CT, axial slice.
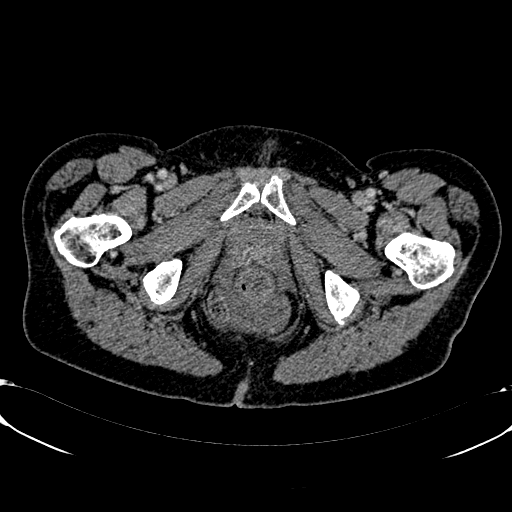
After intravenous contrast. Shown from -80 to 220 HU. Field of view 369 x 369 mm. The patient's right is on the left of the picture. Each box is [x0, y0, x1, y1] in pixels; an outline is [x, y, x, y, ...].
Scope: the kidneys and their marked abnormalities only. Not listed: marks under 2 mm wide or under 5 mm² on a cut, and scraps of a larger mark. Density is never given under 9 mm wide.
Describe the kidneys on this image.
This slice is about 19 cm below the level of the kidneys and shows no kidney.